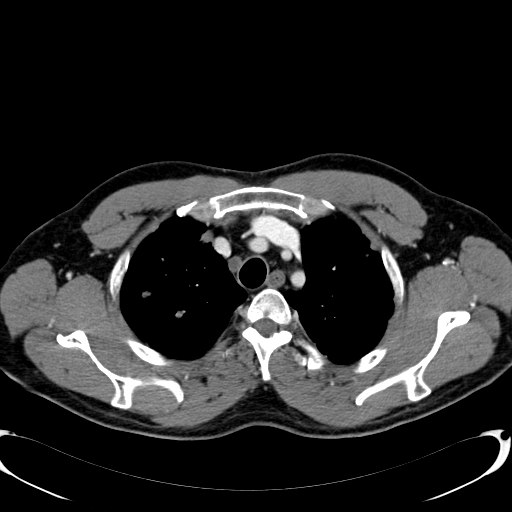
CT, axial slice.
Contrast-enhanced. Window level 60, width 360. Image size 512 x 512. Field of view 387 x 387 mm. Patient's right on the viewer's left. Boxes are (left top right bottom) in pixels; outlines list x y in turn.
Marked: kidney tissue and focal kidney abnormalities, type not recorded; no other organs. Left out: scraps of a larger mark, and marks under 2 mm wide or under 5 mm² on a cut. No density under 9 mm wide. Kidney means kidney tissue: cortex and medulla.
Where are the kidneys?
No kidney is on this slice, which lies about 20 cm above the level of the kidney.
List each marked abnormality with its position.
None.